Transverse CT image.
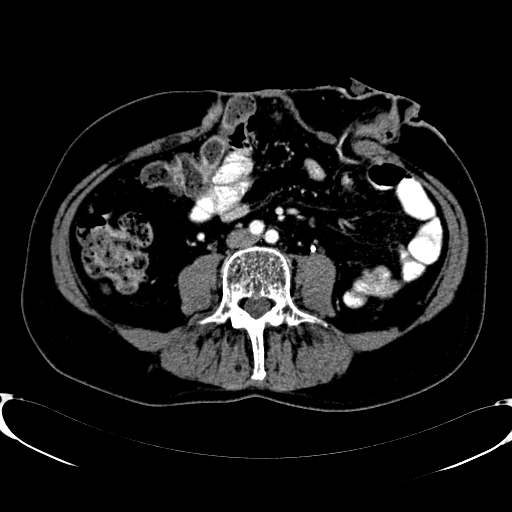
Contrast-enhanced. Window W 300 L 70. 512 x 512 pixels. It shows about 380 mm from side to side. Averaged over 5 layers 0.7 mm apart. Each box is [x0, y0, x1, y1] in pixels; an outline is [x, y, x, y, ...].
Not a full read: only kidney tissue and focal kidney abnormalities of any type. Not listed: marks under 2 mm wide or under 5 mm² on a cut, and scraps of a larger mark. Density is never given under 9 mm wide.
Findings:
No kidney is on this slice, which lies roughly 3 cm below the level of the kidneys.